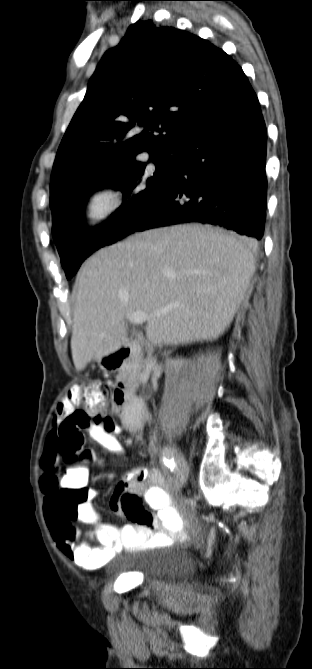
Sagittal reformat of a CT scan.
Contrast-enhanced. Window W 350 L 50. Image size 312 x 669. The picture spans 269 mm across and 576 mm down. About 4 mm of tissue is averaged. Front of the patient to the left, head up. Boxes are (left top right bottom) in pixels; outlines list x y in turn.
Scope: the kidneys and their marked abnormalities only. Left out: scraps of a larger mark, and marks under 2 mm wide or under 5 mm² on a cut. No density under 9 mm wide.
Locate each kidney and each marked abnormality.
The right renal parenchyma is at (120 395 150 432).
No abnormality is recorded in the right kidney on this cut.